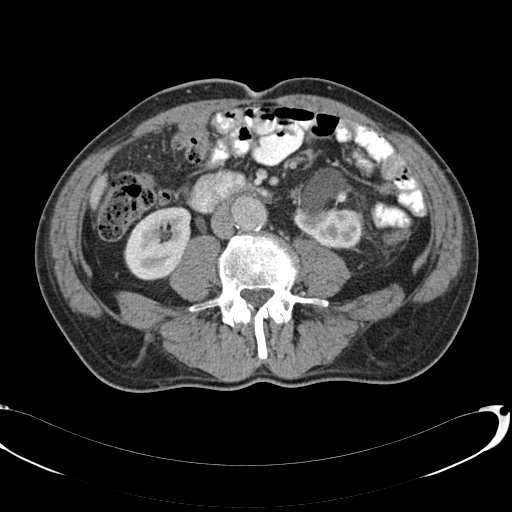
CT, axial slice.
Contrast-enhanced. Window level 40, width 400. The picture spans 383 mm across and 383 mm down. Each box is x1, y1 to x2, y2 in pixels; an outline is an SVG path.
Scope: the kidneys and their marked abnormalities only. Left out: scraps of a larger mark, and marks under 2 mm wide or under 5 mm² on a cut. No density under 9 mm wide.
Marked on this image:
Right kidney tissue: outline M174 207L183 208L190 214V238L188 239L186 250L184 251L182 259L180 260L178 266L167 277L159 279H140L136 277L128 269L126 262V247L132 231L148 215L155 213L159 210Z. Left kidney tissue: outline M299 210L307 212H329L332 210L357 212L362 217V222L360 225L361 234L359 240L353 246L350 247L326 246L310 236L297 224L295 221V215Z.
No abnormality is recorded in either kidney on this cut.